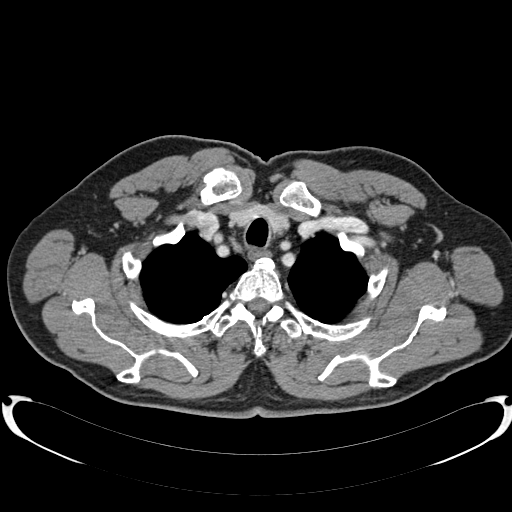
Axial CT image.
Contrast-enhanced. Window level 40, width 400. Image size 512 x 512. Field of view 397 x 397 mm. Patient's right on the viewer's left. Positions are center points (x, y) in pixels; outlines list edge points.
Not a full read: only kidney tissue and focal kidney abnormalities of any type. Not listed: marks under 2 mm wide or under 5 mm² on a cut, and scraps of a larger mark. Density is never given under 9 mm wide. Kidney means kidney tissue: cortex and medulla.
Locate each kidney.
The slice lies above the level of the kidneys, by roughly 25 cm; no kidney tissue is cut.
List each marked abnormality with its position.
None.